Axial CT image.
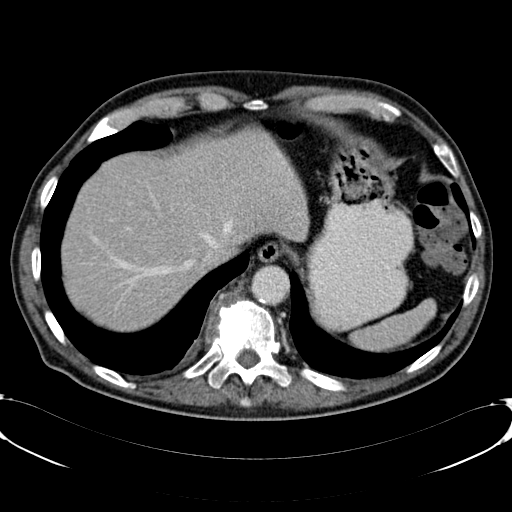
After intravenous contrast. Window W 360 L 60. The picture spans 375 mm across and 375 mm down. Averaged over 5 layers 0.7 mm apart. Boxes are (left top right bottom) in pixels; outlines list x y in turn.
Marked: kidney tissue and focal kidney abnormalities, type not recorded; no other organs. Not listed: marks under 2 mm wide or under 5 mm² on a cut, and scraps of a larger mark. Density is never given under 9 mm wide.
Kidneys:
No kidney is on this slice, which lies roughly 5 cm above the level of the kidneys.